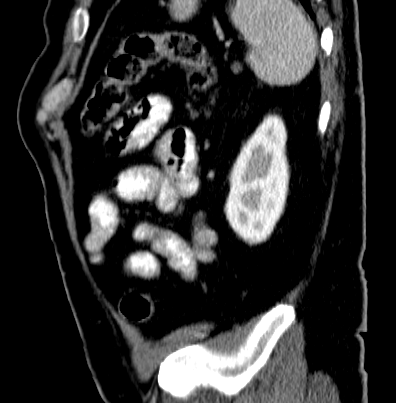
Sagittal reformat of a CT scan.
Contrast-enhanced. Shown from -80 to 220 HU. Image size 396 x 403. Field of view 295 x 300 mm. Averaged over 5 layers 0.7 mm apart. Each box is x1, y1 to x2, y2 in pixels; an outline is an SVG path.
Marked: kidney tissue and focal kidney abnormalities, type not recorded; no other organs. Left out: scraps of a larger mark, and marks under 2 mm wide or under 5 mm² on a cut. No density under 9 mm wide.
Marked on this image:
Left kidney tissue: x1=224 y1=114 x2=290 y2=247.
No lesion is recorded in the left kidney on this cut.